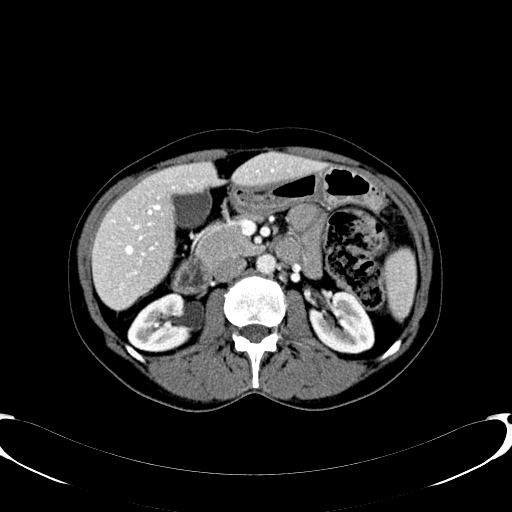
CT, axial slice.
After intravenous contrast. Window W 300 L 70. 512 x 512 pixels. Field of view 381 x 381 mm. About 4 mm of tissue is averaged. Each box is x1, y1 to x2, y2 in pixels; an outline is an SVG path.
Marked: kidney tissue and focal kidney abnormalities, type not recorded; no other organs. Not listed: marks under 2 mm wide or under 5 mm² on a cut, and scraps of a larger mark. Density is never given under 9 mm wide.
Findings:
Right kidney tissue: x1=125 y1=292 x2=193 y2=354. Left kidney x1=307 y1=290 x2=376 y2=355; the slice crosses its interpolar region.
No abnormality is recorded in either kidney on this cut.